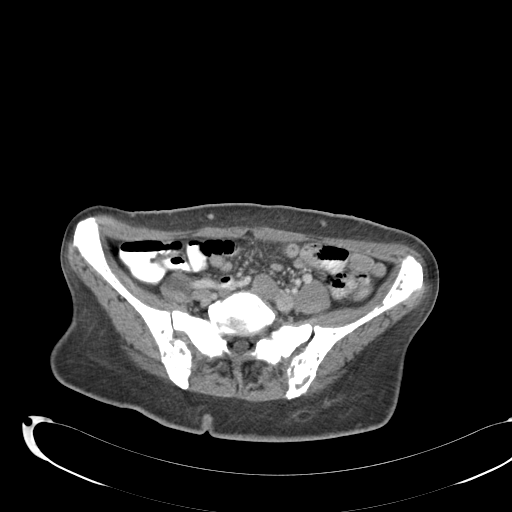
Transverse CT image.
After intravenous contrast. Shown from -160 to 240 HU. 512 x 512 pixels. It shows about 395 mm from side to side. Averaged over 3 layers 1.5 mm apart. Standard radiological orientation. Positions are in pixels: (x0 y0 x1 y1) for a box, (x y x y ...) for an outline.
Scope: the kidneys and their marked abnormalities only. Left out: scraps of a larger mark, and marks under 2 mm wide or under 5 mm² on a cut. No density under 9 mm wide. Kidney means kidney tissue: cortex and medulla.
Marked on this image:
No kidney is on this slice, which lies about 3 cm below the level of the kidneys.